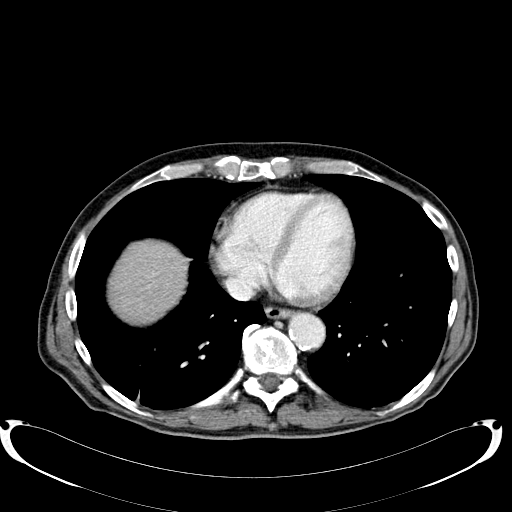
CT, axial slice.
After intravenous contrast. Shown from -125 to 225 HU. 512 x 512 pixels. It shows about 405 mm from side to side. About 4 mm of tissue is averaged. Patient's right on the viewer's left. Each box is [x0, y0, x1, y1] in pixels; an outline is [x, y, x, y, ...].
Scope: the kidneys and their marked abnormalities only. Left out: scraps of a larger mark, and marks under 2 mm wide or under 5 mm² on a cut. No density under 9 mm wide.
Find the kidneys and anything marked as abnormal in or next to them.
This slice is roughly 10 cm above the level of the kidney and shows no kidney.